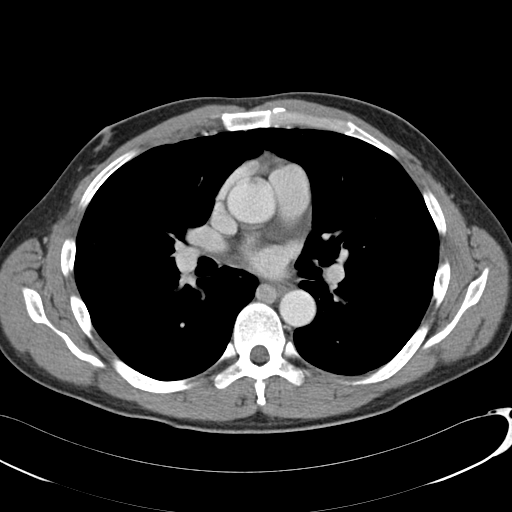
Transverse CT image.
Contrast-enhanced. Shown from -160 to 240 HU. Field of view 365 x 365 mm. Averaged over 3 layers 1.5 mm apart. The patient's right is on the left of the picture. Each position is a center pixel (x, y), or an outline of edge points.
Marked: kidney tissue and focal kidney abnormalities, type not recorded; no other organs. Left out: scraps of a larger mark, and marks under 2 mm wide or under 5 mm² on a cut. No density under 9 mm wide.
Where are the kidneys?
This slice is roughly 15 cm above the level of the kidneys and shows no kidney.
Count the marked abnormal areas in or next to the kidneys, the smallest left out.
None.